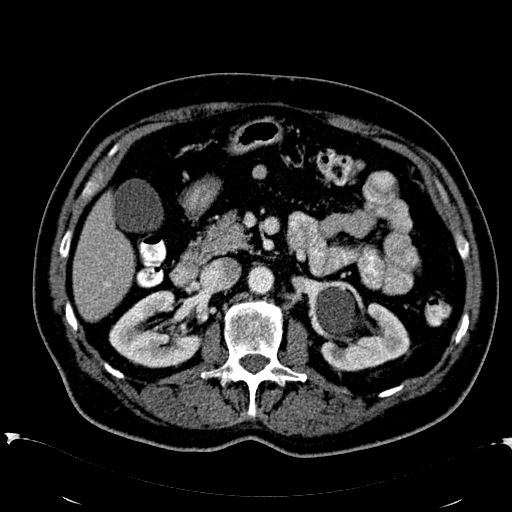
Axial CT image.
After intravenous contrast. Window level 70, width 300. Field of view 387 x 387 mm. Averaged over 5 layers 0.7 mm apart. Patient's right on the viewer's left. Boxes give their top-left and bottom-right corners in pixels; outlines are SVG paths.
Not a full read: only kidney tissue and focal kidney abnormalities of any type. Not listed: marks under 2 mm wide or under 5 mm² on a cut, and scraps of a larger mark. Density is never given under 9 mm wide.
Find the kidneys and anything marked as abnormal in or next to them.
Right kidney x1=107 y1=289 x2=202 y2=369; the slice crosses its interpolar region. Left kidney x1=320 y1=301 x2=411 y2=373; the slice crosses its interpolar region.
No focal abnormality is marked in either kidney on this image.